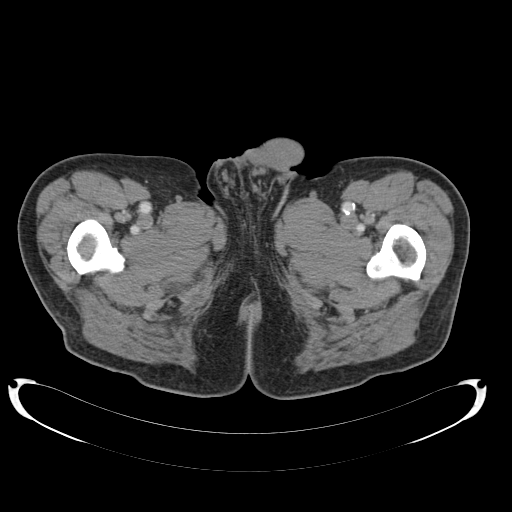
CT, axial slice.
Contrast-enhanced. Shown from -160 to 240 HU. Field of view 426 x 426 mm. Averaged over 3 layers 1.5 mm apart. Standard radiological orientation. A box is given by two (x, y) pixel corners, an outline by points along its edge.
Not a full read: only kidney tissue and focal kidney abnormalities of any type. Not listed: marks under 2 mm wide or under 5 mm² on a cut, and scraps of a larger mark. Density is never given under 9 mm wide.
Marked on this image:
The slice lies below the level of the kidneys, by roughly 24 cm; no kidney tissue is cut.